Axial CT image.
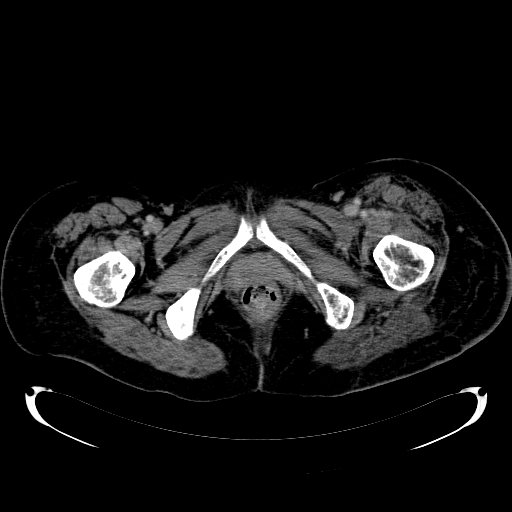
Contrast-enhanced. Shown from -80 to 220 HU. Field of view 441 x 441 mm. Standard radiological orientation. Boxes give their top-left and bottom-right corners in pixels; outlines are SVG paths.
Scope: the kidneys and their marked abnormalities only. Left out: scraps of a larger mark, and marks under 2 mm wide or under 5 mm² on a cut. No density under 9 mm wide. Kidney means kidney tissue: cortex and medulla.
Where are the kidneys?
No kidney is on this slice, which lies roughly 16 cm below the level of the kidneys.
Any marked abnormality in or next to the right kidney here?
No.
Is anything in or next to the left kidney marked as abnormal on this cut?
No.